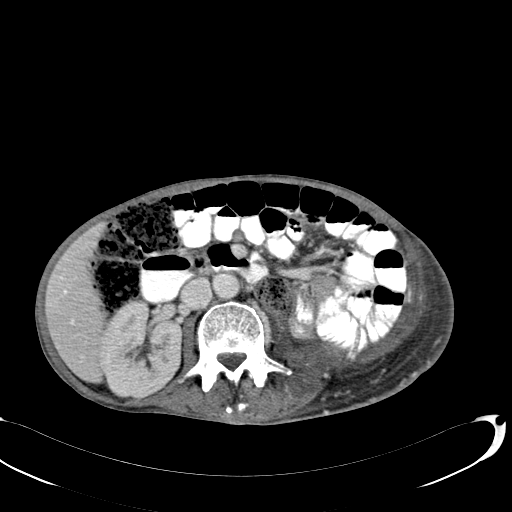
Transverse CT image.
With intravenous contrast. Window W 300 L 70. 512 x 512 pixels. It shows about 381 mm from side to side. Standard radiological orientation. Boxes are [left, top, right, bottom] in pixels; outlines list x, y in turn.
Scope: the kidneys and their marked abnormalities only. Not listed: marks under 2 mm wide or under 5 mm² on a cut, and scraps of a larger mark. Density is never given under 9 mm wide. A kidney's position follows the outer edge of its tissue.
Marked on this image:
Right kidney tissue: [98, 301, 184, 400]. There is no left kidney.
The right kidney shows no marked focal abnormality here.